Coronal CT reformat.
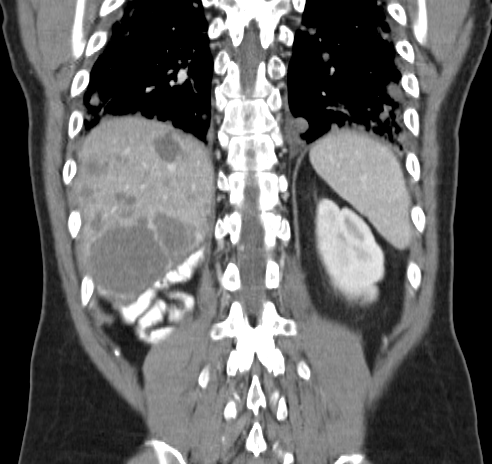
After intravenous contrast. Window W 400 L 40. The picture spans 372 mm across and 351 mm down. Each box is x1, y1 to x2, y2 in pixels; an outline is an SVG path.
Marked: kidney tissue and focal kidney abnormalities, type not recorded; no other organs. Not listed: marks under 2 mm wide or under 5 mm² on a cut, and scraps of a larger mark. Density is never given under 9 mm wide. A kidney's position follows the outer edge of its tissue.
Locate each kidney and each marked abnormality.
No right kidney on this image. Left kidney tissue: outline M323 198L332 200L341 208H351L356 212L368 225L373 234L374 239L381 248L384 255L385 272L383 278L377 285L378 293L376 299L373 301L349 299L333 285L324 267L323 261L319 253V249L317 247L316 239L317 205L319 201Z.